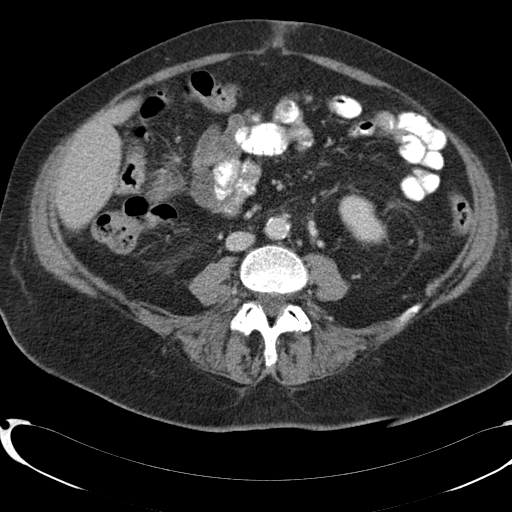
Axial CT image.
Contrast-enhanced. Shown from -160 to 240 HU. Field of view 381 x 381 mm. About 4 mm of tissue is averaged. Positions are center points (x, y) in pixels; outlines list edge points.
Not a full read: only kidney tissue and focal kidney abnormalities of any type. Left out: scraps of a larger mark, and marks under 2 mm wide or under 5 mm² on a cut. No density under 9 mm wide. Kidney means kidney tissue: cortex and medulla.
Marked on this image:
The right kidney is not seen on this cut. Left kidney tissue: outline (349, 195) (359, 195) (372, 203) (372, 205) (375, 208) (376, 217) (386, 224) (386, 239) (384, 239) (380, 243) (364, 243) (357, 241) (353, 237) (352, 233) (345, 226) (343, 220) (341, 219) (339, 211) (341, 200) (345, 196).
No lesion is recorded in the left kidney on this cut.